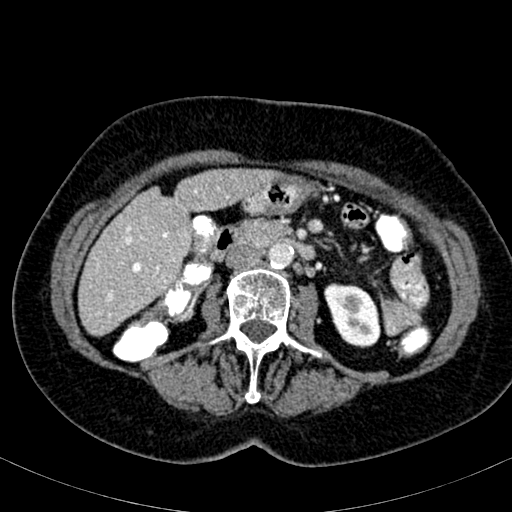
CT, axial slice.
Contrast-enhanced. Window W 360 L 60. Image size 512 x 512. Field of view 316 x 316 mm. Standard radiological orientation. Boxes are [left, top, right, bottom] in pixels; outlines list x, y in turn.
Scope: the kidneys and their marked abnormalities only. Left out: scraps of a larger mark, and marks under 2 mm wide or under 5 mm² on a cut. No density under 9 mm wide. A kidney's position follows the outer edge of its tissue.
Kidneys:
This cut lies at the very end of the right kidney. Left kidney tissue: outline [331, 284, 353, 285, 354, 287, 361, 288, 364, 292, 368, 293, 369, 297, 373, 300, 374, 305, 376, 306, 376, 310, 378, 311, 379, 319, 379, 339, 373, 345, 369, 345, 368, 347, 353, 345, 352, 343, 347, 342, 343, 339, 340, 333, 337, 331, 337, 328, 334, 324, 334, 319, 332, 318, 331, 309, 327, 305, 326, 300, 326, 288, 327, 285], cut through its lower third.
The left kidney shows no marked abnormality here.